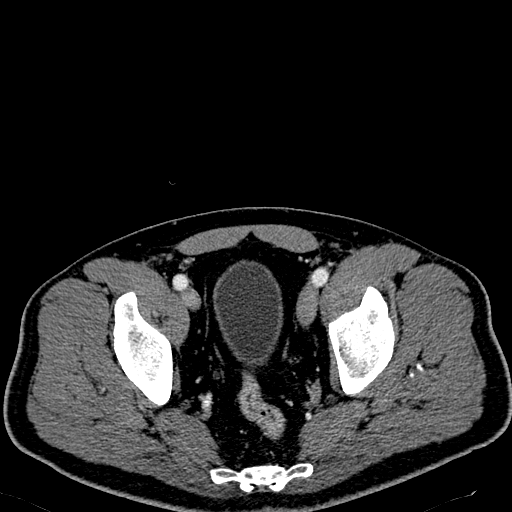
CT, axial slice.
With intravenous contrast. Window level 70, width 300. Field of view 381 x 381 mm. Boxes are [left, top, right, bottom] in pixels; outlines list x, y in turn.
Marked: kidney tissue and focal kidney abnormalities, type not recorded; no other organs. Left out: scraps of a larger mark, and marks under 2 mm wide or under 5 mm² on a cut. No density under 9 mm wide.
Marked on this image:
The slice lies below the level of the kidneys, by roughly 16 cm; no kidney tissue is cut.